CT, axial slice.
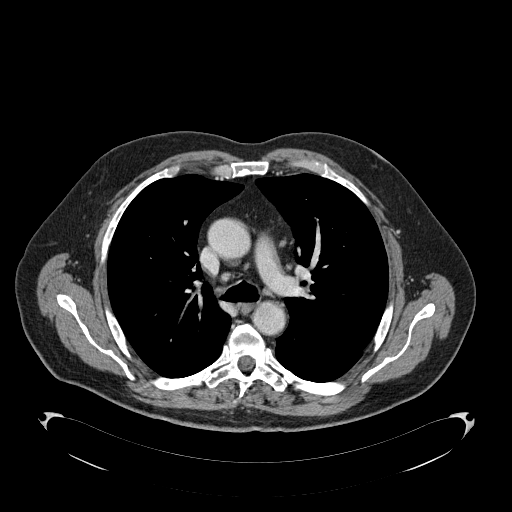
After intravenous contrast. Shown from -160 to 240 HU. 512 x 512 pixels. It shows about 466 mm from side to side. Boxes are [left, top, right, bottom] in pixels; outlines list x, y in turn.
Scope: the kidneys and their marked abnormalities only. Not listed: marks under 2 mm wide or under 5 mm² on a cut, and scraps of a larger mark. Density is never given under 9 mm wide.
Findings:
The slice lies above the level of the kidneys, by roughly 21 cm; no kidney tissue is cut.